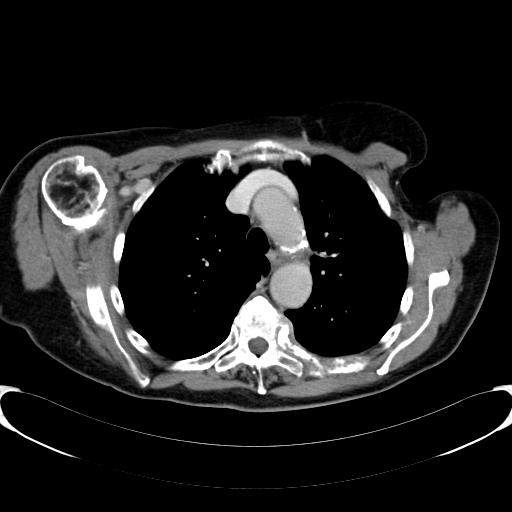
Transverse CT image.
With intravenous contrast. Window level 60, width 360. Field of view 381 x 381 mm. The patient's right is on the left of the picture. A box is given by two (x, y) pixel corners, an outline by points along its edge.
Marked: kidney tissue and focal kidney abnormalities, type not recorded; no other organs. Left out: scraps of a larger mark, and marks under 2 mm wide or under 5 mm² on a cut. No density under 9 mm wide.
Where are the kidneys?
This slice is roughly 14 cm above the level of the kidneys and shows no kidney.
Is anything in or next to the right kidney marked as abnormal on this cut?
No.
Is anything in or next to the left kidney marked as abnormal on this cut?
No.